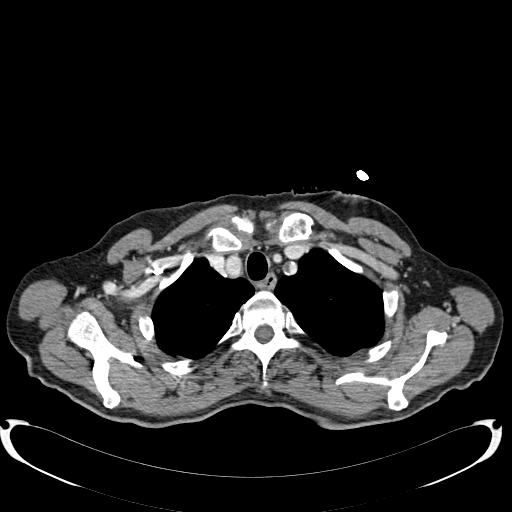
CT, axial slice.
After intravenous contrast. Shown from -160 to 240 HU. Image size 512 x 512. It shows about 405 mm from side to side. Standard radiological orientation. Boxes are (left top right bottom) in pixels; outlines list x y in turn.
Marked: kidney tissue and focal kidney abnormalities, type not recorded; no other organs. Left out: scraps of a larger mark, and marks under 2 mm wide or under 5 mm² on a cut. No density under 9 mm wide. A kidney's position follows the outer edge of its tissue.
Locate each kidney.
No kidney is on this slice, which lies roughly 26 cm above the level of the kidney.
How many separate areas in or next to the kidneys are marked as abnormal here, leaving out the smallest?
None.